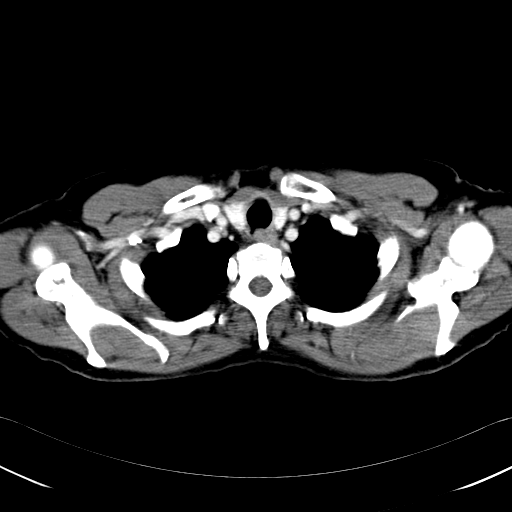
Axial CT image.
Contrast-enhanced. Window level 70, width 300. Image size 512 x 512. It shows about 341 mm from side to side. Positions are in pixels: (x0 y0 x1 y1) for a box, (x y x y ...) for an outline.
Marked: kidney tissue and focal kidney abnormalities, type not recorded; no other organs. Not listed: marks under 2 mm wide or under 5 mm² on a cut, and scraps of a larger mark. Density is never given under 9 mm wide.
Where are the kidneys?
This slice is about 21 cm above the level of the kidneys and shows no kidney.
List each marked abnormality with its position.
None.